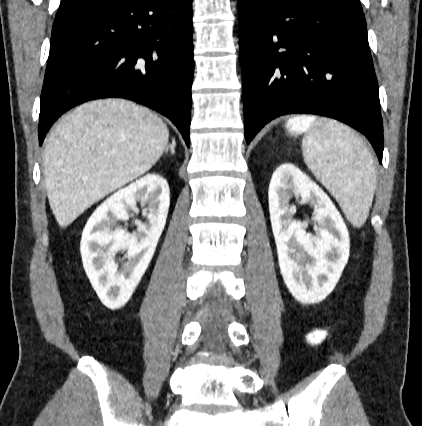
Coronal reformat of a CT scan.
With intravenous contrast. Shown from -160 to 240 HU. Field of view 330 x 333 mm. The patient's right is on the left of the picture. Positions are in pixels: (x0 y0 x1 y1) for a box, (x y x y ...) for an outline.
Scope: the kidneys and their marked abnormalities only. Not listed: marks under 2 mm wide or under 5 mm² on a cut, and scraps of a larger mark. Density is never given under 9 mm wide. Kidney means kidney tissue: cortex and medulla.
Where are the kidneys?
Right kidney tissue: (78 172 172 310). Left kidney (266 161 352 306).
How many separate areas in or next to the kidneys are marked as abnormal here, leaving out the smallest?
None.
No abnormality is recorded in either kidney on this cut.